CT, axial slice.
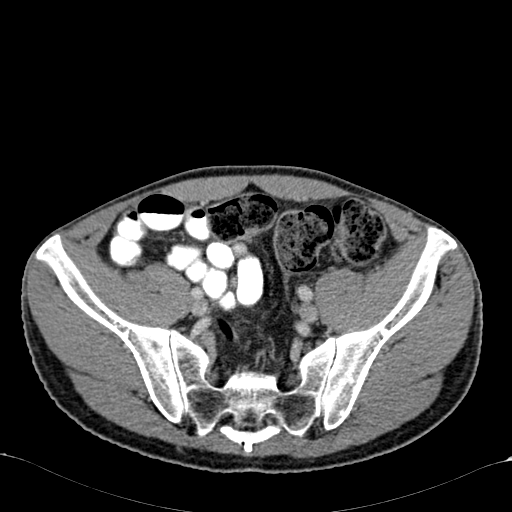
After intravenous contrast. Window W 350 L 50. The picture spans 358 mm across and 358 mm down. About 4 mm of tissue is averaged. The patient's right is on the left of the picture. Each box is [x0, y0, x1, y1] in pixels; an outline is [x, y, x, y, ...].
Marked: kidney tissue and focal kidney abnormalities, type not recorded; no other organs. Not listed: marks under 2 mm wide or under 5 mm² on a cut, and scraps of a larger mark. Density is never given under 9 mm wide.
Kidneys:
This slice is roughly 9 cm below the level of the kidney and shows no kidney.